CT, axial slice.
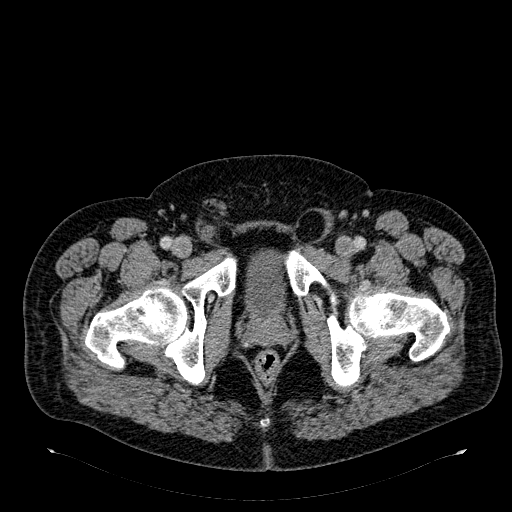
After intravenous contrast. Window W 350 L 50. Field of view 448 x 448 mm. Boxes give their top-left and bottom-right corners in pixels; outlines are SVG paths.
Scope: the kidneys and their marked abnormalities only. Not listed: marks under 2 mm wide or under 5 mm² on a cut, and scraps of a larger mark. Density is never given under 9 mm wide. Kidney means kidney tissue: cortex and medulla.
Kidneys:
The slice lies below the level of the kidneys, by roughly 23 cm; no kidney tissue is cut.